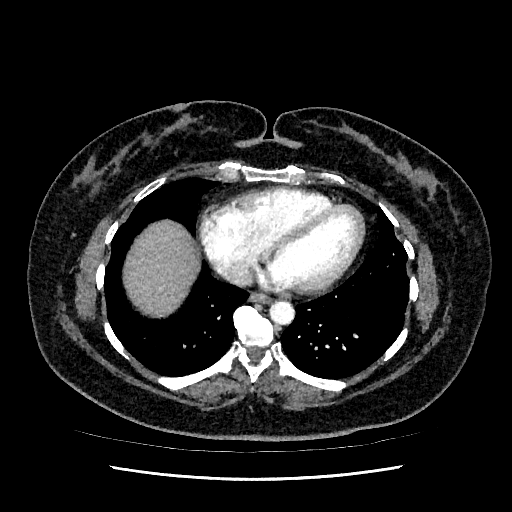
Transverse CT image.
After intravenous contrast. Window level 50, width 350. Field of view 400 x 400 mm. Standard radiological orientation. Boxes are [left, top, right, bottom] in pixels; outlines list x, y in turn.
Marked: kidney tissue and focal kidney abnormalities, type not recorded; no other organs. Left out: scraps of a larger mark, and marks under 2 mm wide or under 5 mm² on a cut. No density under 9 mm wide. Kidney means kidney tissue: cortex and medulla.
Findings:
The slice lies above the level of the kidneys, by about 8 cm; no kidney tissue is cut.